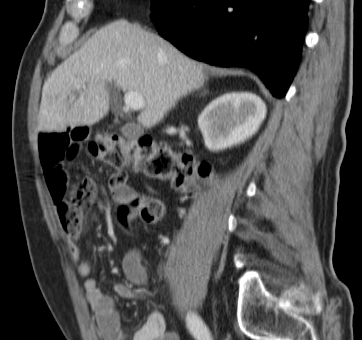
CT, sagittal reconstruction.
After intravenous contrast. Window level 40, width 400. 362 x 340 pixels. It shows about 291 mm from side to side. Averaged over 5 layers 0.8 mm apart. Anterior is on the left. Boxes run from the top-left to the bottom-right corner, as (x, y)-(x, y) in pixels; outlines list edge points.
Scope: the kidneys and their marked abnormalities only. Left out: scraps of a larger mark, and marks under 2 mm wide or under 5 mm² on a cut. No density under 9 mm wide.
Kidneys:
Right kidney tissue: outline (230, 92) (245, 92) (255, 94) (265, 104) (266, 114) (259, 129) (248, 139) (227, 149) (219, 151) (209, 150) (205, 145) (200, 130) (198, 121) (199, 115) (207, 105) (216, 97) (220, 97).
The right kidney shows no marked abnormality here.